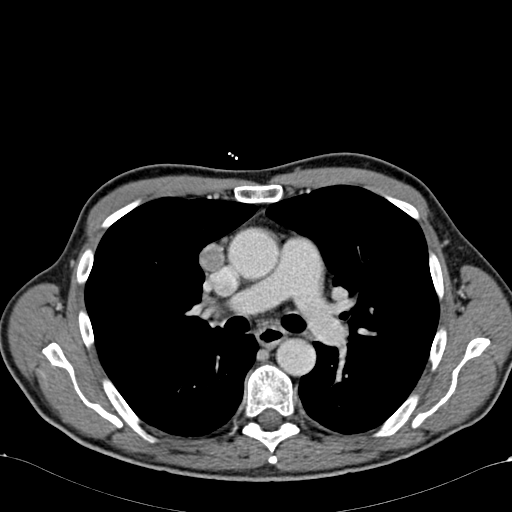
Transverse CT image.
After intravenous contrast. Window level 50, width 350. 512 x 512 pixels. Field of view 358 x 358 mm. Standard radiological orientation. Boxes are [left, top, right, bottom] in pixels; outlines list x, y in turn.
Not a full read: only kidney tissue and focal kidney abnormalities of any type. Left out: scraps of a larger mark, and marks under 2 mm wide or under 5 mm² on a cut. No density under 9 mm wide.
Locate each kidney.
This slice is roughly 16 cm above the level of the kidney and shows no kidney.
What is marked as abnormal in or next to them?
None.